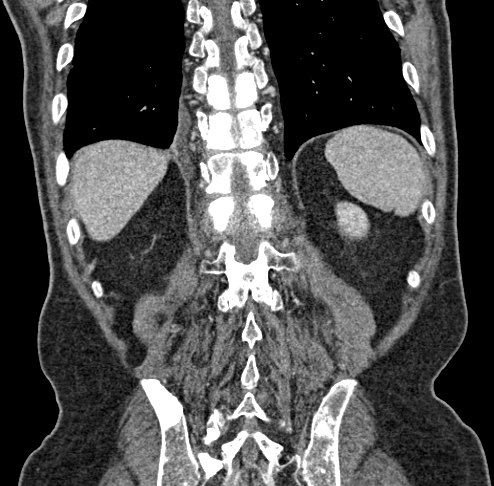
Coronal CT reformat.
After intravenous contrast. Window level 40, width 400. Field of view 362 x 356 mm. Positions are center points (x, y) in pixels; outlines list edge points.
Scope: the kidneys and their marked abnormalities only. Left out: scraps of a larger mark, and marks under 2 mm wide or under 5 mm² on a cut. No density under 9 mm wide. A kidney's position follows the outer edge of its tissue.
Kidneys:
No right kidney on this image. Left kidney tissue: outline (340, 203) (351, 203) (361, 208) (367, 215) (367, 222) (369, 225) (369, 230) (364, 231) (363, 235) (359, 239) (349, 239) (345, 235) (343, 235) (340, 229) (340, 226) (338, 224) (336, 213) (336, 207).
No focal lesion is recorded in the left kidney on this cut.